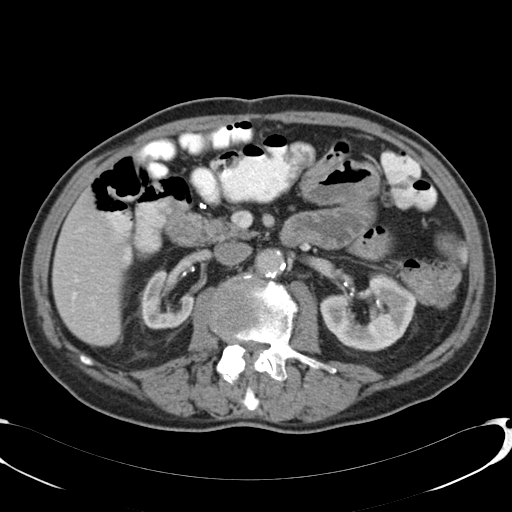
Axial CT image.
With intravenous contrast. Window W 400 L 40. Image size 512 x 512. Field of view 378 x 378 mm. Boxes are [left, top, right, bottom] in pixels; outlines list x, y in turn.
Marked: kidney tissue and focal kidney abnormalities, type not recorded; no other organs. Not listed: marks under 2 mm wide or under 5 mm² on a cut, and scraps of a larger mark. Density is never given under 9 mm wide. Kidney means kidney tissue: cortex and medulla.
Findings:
Right kidney tissue: outline [159, 272, 165, 272, 167, 275, 165, 284, 157, 296, 157, 303, 161, 307, 160, 309, 164, 314, 170, 315, 173, 312, 180, 311, 183, 308, 185, 296, 193, 296, 194, 298, 194, 306, 192, 308, 190, 316, 181, 325, 170, 329, 151, 329, 154, 327, 146, 322, 143, 314, 144, 292, 149, 281]. Left kidney tissue: outline [374, 274, 385, 275, 388, 278, 393, 279, 395, 282, 400, 284, 410, 293, 412, 293, 416, 297, 416, 307, 414, 308, 412, 321, 409, 323, 404, 335, 396, 343, 391, 345, 390, 347, 378, 349, 377, 351, 368, 351, 367, 349, 349, 347, 348, 345, 341, 343, 337, 339, 335, 334, 330, 332, 328, 327, 326, 326, 324, 318, 322, 317, 321, 303, 325, 298, 331, 297, 332, 295, 344, 295, 349, 301, 349, 308, 351, 309, 354, 319, 359, 324, 364, 326, 369, 324, 374, 318, 380, 316, 382, 313, 387, 311, 387, 307, 385, 304, 382, 303, 381, 305, 378, 305, 377, 298, 371, 293, 368, 287, 370, 286, 371, 275].
No focal abnormality is marked in either kidney on this image.